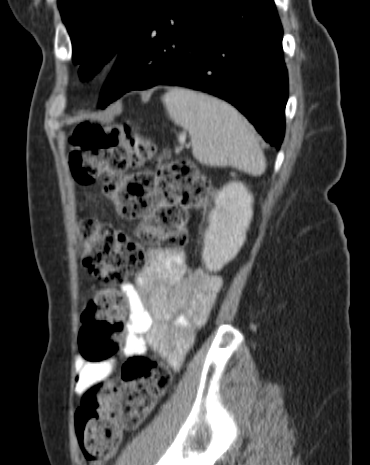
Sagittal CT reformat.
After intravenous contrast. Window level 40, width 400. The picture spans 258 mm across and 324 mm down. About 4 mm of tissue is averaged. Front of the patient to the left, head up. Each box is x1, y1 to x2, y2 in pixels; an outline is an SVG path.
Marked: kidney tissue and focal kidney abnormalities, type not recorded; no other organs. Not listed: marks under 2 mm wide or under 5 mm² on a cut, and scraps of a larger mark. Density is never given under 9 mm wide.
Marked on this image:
Left kidney tissue: x1=200 y1=180 x2=254 y2=274.
No focal abnormality is marked in the left kidney on this image.